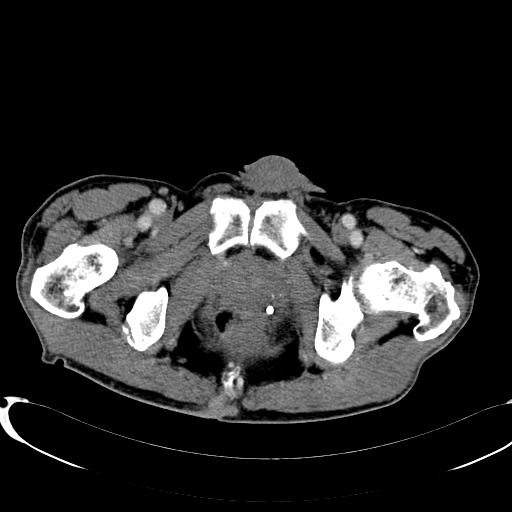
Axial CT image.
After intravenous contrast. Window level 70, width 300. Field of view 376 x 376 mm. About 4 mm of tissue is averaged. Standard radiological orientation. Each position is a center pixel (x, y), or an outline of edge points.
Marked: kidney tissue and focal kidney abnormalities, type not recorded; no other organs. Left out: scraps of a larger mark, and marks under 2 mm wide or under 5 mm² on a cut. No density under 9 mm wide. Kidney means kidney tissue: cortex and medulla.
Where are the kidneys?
This slice is roughly 21 cm below the level of the kidneys and shows no kidney.
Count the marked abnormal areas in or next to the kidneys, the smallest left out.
None.